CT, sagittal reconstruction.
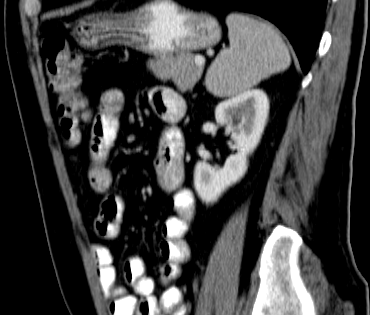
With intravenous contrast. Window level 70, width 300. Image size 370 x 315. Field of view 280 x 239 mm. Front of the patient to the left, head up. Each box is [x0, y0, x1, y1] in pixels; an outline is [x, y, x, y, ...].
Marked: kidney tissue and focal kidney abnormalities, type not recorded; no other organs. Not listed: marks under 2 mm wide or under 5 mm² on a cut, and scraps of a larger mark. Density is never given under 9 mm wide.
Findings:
Left kidney tissue: outline [255, 89, 260, 89, 267, 95, 269, 102, 269, 111, 268, 119, 260, 141, 249, 158, 247, 170, 244, 176, 237, 183, 230, 187, 216, 202, 212, 203, 209, 201, 207, 203, 203, 203, 198, 198, 194, 188, 194, 169, 197, 162, 203, 160, 212, 166, 218, 166, 220, 168, 227, 159, 238, 150, 238, 146, 236, 142, 231, 140, 226, 134, 226, 129, 223, 126, 219, 125, 215, 120, 215, 110, 219, 103, 234, 96].
| Finding and side | Description | Size on this cut | Attenuation | Position |
|---|---|---|---|---|
| focal lesion, left kidney | smaller than 5 mm in this plane | - | - | [206, 201, 212, 207] |